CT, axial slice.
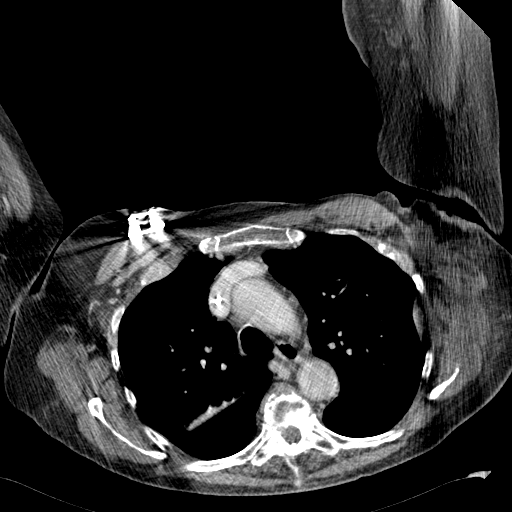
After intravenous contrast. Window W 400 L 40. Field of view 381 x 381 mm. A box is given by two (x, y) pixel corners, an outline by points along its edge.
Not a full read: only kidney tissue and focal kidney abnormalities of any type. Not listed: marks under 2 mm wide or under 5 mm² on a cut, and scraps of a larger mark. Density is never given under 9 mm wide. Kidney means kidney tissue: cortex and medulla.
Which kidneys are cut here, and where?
No kidney is on this slice, which lies about 14 cm above the level of the kidneys.
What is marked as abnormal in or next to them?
None.